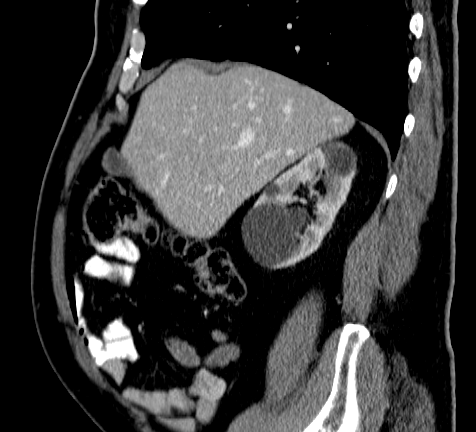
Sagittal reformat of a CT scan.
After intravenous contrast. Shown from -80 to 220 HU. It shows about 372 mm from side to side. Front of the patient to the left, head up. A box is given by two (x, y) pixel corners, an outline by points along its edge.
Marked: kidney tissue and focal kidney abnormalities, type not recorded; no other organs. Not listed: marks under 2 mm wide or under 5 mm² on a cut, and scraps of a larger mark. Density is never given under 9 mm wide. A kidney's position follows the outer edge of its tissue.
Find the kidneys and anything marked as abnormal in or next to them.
Right kidney tissue: outline (317, 148) (320, 148) (328, 160) (327, 166) (330, 168) (328, 172) (331, 175) (344, 177) (354, 173) (354, 180) (348, 191) (346, 202) (337, 214) (333, 226) (325, 237) (320, 247) (301, 261) (294, 263) (283, 269) (276, 269) (276, 265) (292, 254) (297, 248) (296, 237) (298, 233) (307, 234) (309, 232) (309, 223) (312, 221) (316, 214) (318, 204) (325, 194) (327, 185) (324, 180) (315, 179) (312, 182) (302, 186) (293, 194) (292, 202) (286, 209) (286, 211) (283, 211) (279, 206) (272, 202) (266, 202) (257, 206) (255, 205) (263, 194) (269, 198) (274, 198) (282, 190) (276, 181) (279, 177).
| Finding and side | Description | Size on this cut | Attenuation | Position |
|---|---|---|---|---|
| focal abnormality, right kidney | anterior lower pole | 56 x 48 mm | average density 10 HU, close to water in density, lower than the kidney tissue beside it (about 90 HU) | outline (265, 202) (273, 202) (282, 207) (284, 211) (287, 207) (300, 207) (305, 209) (308, 212) (309, 217) (306, 227) (298, 233) (296, 238) (296, 251) (280, 263) (275, 268) (274, 271) (269, 271) (266, 268) (262, 267) (251, 256) (244, 245) (242, 238) (242, 223) (247, 212) (254, 209) (255, 206) |
| focal abnormality, right kidney | anterior mid portion | 14 x 13 mm | about 15 HU inside, near water density | (263, 180)-(283, 199) |
| focal abnormality, right kidney | posterior upper pole | 35 x 26 mm | mean about 10 HU, hypodense to the adjacent parenchyma (85 HU) | outline (325, 142) (343, 142) (344, 144) (342, 146) (344, 147) (348, 147) (353, 151) (357, 160) (354, 172) (350, 176) (341, 177) (330, 175) (328, 173) (330, 169) (327, 167) (328, 161) (318, 146) (318, 144) (322, 144) |